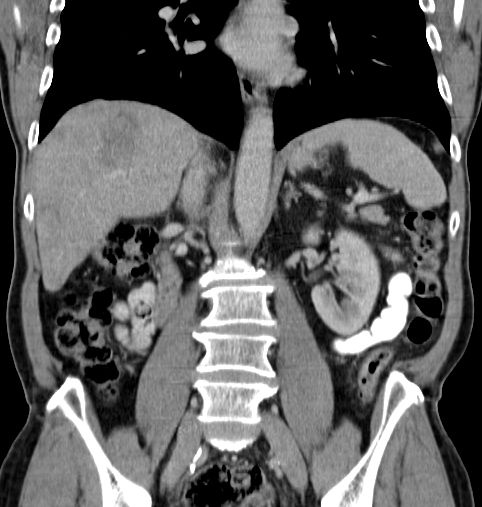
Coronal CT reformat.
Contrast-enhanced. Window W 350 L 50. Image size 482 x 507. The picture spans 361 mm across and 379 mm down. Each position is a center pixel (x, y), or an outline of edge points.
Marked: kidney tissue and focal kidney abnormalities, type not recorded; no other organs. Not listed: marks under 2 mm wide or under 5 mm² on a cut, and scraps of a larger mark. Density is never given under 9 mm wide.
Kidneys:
The right kidney is not seen on this cut. Left kidney tissue: in two parts, outline (310, 229) (318, 229) (320, 232) (319, 241) (316, 244) (308, 244) (303, 240) and outline (344, 230) (349, 230) (360, 235) (367, 242) (374, 257) (377, 260) (378, 277) (380, 281) (372, 311) (366, 323) (361, 329) (348, 336) (340, 335) (324, 324) (317, 312) (315, 304) (312, 299) (313, 288) (319, 286) (330, 288) (333, 291) (335, 298) (340, 303) (343, 303) (345, 301) (347, 292) (344, 290) (344, 286) (346, 285) (340, 279) (337, 278) (337, 264) (339, 259) (340, 247) (336, 235).
No abnormality is recorded in the left kidney on this cut.